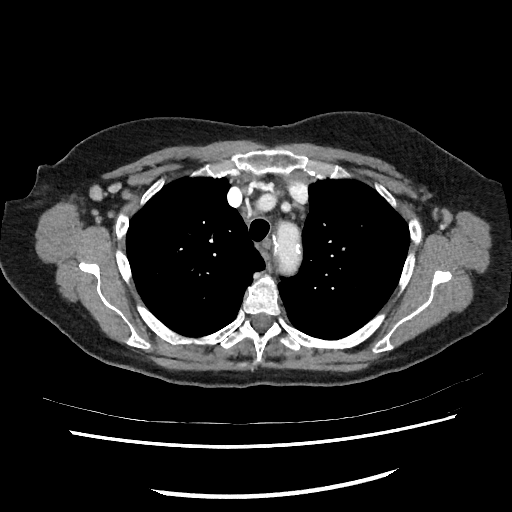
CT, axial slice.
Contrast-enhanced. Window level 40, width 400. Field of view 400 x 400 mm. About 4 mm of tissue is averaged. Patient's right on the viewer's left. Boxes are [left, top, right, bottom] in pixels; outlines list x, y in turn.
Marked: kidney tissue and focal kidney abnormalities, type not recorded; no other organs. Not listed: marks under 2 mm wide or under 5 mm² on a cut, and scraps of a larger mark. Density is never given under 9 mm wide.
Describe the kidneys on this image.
No kidney is on this slice, which lies roughly 18 cm above the level of the kidneys.